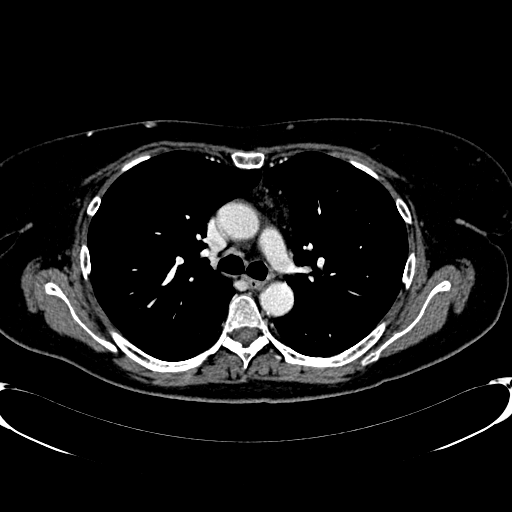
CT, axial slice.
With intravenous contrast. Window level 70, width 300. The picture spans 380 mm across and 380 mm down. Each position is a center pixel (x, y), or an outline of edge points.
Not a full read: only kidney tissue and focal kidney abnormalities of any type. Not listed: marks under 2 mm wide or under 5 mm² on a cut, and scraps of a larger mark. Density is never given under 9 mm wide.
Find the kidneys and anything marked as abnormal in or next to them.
The slice lies above the level of the kidney, by about 18 cm; no kidney tissue is cut.